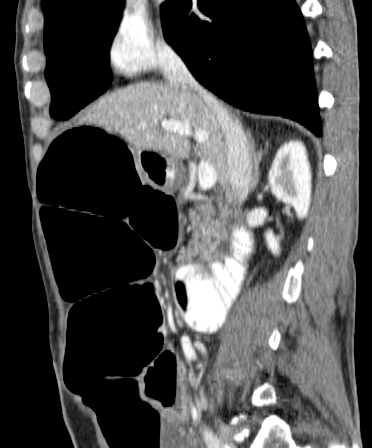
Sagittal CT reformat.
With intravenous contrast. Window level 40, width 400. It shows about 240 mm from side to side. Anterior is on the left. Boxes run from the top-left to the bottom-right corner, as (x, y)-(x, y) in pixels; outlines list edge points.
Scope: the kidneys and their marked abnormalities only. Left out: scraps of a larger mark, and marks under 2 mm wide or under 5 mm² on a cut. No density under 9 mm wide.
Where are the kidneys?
Right kidney tissue: in two parts, (264, 228)-(283, 255) and outline (287, 142) (300, 142) (303, 144) (304, 150) (309, 158) (309, 172) (311, 175) (312, 195) (307, 213) (304, 218) (300, 218) (298, 216) (294, 207) (284, 204) (282, 200) (279, 200) (275, 197) (272, 193) (268, 180) (277, 155) (281, 147).
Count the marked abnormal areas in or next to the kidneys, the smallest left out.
None.
No focal abnormality is marked in the right kidney on this image.